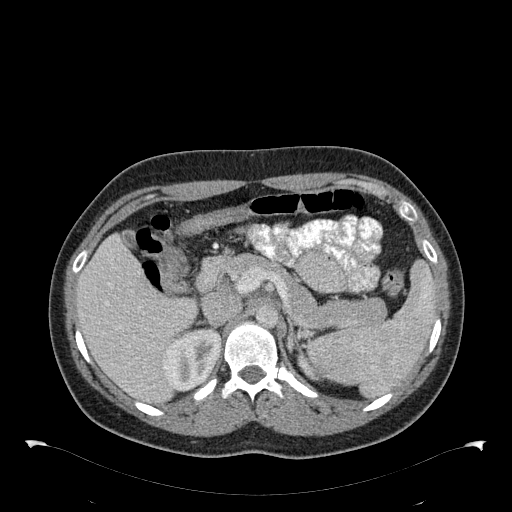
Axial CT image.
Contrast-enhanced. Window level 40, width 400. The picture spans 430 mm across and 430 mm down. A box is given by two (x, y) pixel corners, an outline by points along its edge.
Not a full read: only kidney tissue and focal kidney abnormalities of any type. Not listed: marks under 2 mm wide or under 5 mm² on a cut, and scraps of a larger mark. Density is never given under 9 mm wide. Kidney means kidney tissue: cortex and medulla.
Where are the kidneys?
Right kidney (162, 329)-(223, 393), cut through its upper third. Left kidney tissue: (296, 352)-(320, 382), at the level of its upper third.
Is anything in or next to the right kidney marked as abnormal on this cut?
No. The right kidney shows no marked lesion here.
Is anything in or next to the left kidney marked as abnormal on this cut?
No. No focal abnormality is marked in the left kidney on this image.